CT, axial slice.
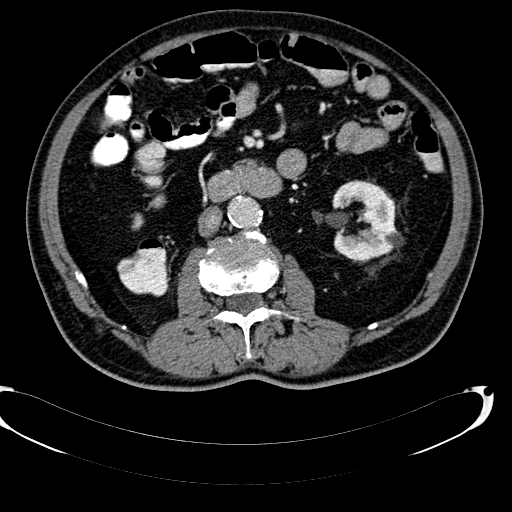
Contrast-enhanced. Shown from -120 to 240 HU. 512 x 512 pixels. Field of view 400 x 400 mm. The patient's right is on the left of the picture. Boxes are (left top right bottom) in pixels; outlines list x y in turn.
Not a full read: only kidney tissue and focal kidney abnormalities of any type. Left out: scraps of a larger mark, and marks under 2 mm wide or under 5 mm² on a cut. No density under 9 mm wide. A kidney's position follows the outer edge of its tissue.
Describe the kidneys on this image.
The right renal fossa holds no kidney. Left kidney tissue: outline (353 181 369 182 380 187 390 198 395 207 394 225 396 232 386 234 384 236 392 245 396 246 397 249 389 251 384 255 366 261 356 261 349 259 340 254 334 247 335 236 338 231 342 230 346 234 351 234 358 237 362 230 366 229 369 226 369 224 365 219 367 211 366 207 359 201 344 202 344 203 348 203 345 204 340 208 333 206 334 196 337 191 342 186), cut through its mid portion.
The left kidney has a focal abnormality of 18 x 11 mm, posterolateral part, at (383 231 407 248); average density 0 HU, lower than the kidney tissue beside it (about 165 HU).